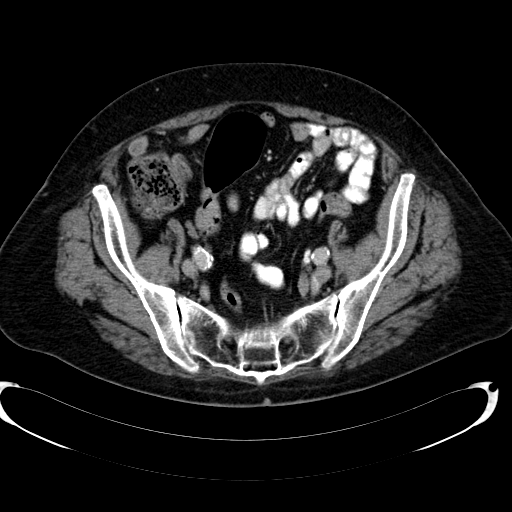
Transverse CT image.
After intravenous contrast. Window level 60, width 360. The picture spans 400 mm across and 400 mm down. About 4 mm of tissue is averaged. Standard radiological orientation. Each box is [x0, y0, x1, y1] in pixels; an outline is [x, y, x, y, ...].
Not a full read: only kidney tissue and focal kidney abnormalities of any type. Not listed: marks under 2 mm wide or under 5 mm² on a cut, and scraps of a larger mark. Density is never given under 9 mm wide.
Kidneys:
The slice lies below the level of the kidneys, by roughly 6 cm; no kidney tissue is cut.